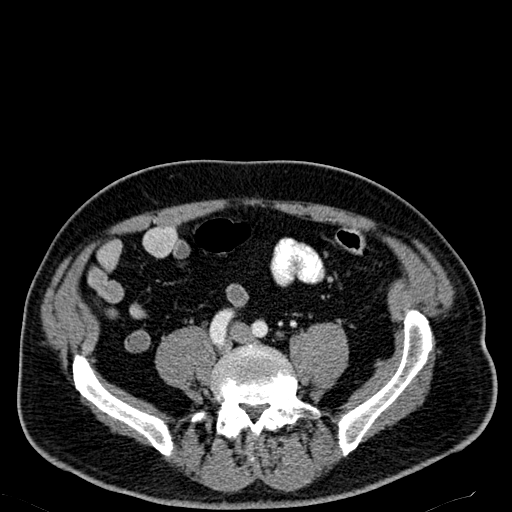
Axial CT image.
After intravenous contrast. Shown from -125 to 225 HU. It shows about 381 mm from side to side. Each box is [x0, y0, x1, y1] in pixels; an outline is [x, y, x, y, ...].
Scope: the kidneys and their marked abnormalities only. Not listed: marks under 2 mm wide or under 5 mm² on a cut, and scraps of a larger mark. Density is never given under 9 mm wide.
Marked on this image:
No kidney is on this slice, which lies about 6 cm below the level of the kidneys.